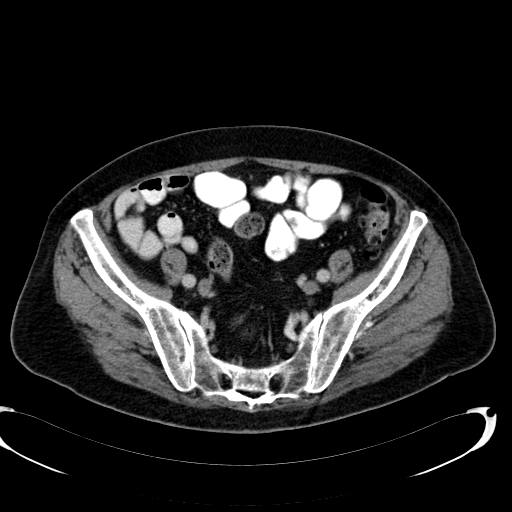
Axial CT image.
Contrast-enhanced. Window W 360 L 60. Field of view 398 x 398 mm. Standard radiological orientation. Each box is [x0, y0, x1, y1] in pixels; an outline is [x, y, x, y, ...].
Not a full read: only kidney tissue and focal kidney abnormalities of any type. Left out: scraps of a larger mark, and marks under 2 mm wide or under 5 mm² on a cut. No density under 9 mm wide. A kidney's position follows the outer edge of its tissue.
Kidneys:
No kidney is on this slice, which lies about 11 cm below the level of the kidneys.